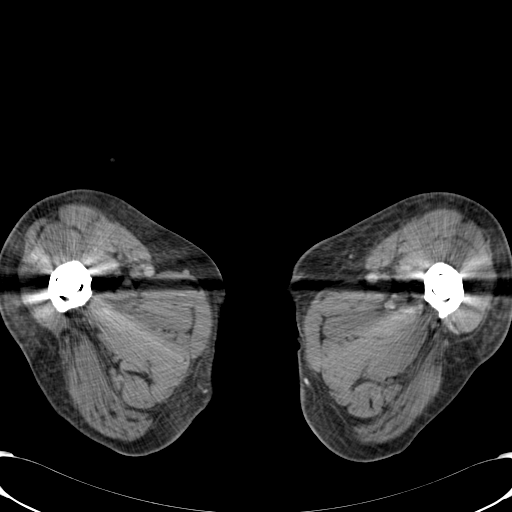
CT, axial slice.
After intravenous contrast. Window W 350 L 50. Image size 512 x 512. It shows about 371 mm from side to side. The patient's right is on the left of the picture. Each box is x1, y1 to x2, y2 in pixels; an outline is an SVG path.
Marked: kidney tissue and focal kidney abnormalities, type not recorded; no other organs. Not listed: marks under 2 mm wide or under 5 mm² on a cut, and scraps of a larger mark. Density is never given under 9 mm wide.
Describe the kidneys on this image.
The slice lies below the level of the kidneys, by about 25 cm; no kidney tissue is cut.